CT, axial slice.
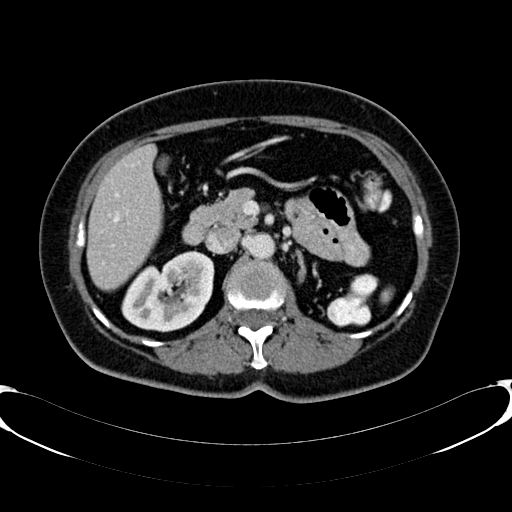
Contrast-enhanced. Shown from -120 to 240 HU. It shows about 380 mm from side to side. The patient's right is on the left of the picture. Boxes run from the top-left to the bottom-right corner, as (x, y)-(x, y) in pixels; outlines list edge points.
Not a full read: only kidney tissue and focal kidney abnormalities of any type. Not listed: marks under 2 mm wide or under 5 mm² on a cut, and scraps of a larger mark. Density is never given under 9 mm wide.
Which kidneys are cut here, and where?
The right renal parenchyma is at (119, 249)-(216, 334); the slice crosses its upper third. There is no left kidney.
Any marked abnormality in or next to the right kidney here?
No. The right kidney shows no marked lesion here.
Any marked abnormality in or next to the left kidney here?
No.